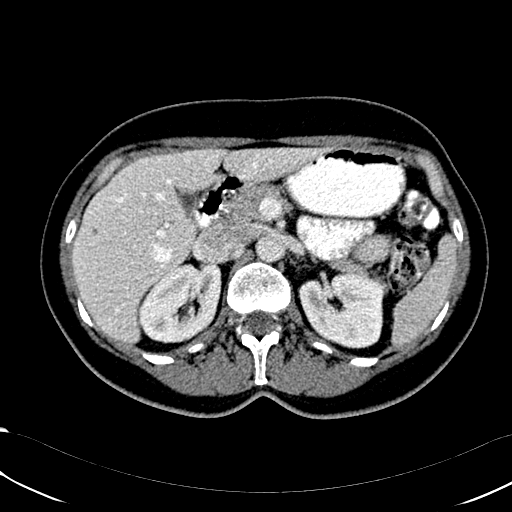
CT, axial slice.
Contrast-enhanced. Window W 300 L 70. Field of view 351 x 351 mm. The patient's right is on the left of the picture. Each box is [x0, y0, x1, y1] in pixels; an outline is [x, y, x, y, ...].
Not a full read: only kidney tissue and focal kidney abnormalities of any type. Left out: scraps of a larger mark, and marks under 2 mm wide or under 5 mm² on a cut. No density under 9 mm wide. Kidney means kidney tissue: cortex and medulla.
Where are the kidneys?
Right kidney tissue: outline [184, 265, 191, 265, 196, 270, 202, 270, 204, 267, 219, 268, 220, 295, 219, 300, 217, 301, 216, 314, 214, 315, 212, 322, 203, 331, 194, 335, 188, 340, 179, 341, 178, 343, 163, 343, 162, 341, 153, 340, 146, 333, 140, 322, 140, 312, 141, 308, 143, 307, 143, 303, 146, 301, 147, 296, 155, 288, 156, 284, 160, 280, 164, 279, 172, 271, 176, 270, 179, 267, 183, 267]. Left kidney tissue: outline [338, 275, 350, 275, 365, 278, 376, 282, 382, 288, 382, 331, 380, 338, 375, 344, 364, 348, 352, 348, 342, 346, 326, 339, 309, 324, 300, 302, 299, 292, 301, 287, 305, 283, 311, 281, 321, 284, 325, 289, 325, 298, 336, 310, 339, 310, 341, 312, 342, 310, 342, 305, 333, 298, 330, 292, 333, 280].
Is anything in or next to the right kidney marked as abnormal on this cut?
No. No focal abnormality is marked in the right kidney on this image.
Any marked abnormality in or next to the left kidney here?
None to list on this cut.